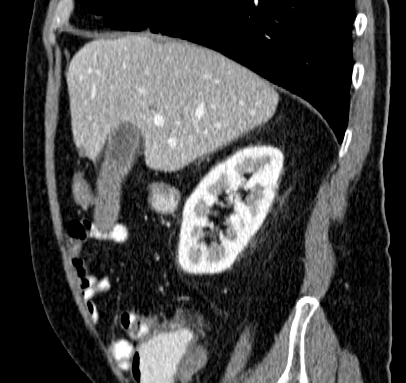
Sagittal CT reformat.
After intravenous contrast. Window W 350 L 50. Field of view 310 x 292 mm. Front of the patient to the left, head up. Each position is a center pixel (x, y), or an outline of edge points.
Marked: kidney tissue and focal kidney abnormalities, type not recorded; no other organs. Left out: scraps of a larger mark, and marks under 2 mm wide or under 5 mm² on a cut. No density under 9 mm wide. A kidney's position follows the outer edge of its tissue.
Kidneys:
Right kidney tissue: outline (255, 145) (270, 145) (278, 149) (283, 154) (283, 170) (280, 174) (280, 179) (277, 182) (277, 191) (275, 194) (275, 198) (273, 200) (271, 208) (268, 211) (266, 220) (255, 236) (248, 243) (246, 249) (234, 262) (230, 269) (227, 269) (222, 273) (216, 273) (214, 275) (191, 275) (189, 273) (186, 273) (179, 263) (179, 241) (180, 230) (182, 228) (183, 223) (183, 210) (187, 200) (192, 192) (196, 189) (196, 187) (214, 167) (222, 163) (238, 151) (246, 147) (253, 147).
No lesion is recorded in the right kidney on this cut.